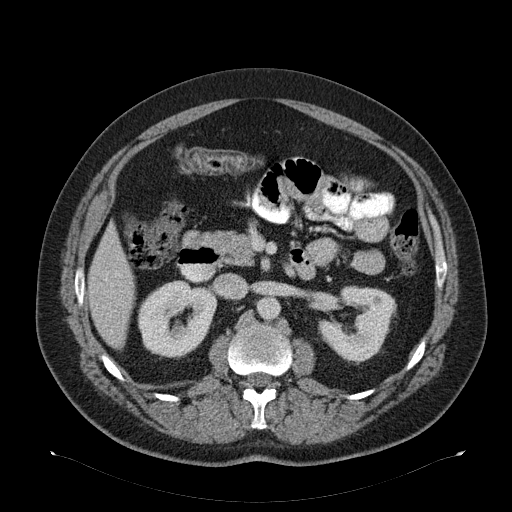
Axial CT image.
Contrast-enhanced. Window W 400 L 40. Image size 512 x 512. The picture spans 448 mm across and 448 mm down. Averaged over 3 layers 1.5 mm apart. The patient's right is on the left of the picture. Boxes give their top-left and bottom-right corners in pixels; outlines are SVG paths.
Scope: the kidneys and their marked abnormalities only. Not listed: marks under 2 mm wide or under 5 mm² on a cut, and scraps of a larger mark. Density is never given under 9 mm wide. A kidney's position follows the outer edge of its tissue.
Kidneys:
The right renal parenchyma is at x1=137 y1=279 x2=219 y2=359. Left kidney tissue: x1=318 y1=284 x2=397 y2=362, cut through its mid portion.
| Finding and side | Description | Size on this cut | Attenuation | Position |
|---|---|---|---|---|
| focal lesion, left kidney | anterolateral part | 0.7 x 0.7 cm | - | x1=373 y1=295 x2=383 y2=305 |
The right kidney shows no marked focal lesion here.